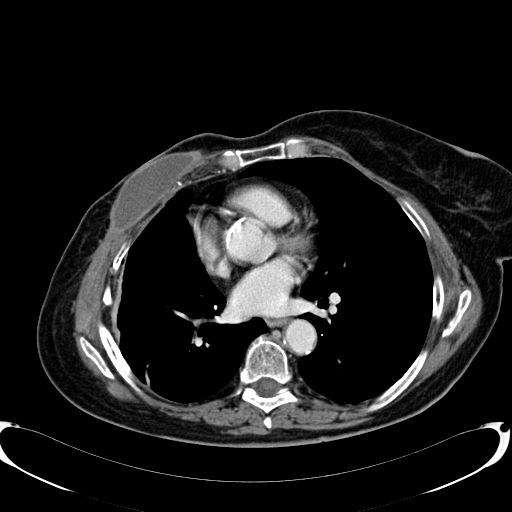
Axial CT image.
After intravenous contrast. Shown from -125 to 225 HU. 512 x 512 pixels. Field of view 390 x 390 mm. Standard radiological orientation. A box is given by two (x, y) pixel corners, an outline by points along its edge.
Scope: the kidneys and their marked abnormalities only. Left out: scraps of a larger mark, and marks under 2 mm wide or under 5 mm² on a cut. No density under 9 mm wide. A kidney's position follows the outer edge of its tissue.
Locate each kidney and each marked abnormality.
No kidney is on this slice, which lies roughly 13 cm above the level of the kidney.